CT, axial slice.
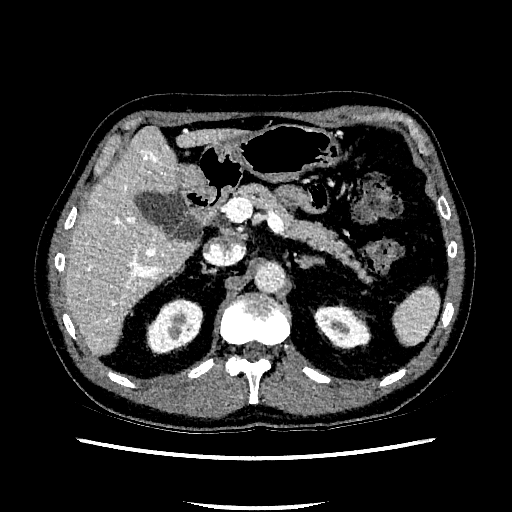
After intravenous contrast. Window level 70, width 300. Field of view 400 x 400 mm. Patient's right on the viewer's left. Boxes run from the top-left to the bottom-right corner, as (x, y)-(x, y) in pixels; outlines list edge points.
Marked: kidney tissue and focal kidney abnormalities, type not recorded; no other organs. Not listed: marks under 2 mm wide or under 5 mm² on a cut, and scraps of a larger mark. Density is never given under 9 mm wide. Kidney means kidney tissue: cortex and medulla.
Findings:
Right kidney tissue: (145, 298)-(204, 355), at the level of its upper third. Left kidney (313, 304)-(373, 350); the slice crosses its upper third.
No focal abnormality is recorded in either kidney on this cut.